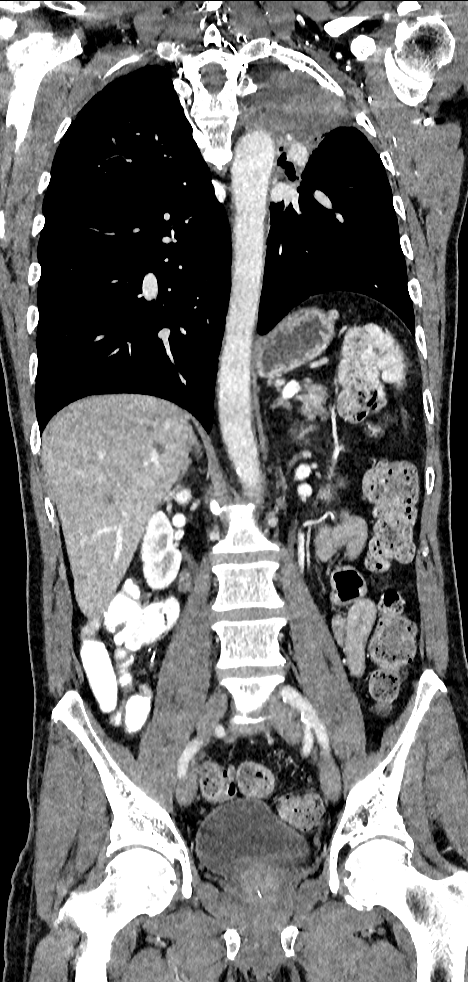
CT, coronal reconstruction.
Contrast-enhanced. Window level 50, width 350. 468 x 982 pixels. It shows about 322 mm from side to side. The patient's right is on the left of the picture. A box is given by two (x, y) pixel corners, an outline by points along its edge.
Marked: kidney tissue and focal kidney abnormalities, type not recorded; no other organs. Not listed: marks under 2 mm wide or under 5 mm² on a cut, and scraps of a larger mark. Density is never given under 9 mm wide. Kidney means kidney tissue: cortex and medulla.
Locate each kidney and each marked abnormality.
Right kidney tissue: (139, 510)-(183, 593). Left kidney tissue: (321, 488)-(334, 500).